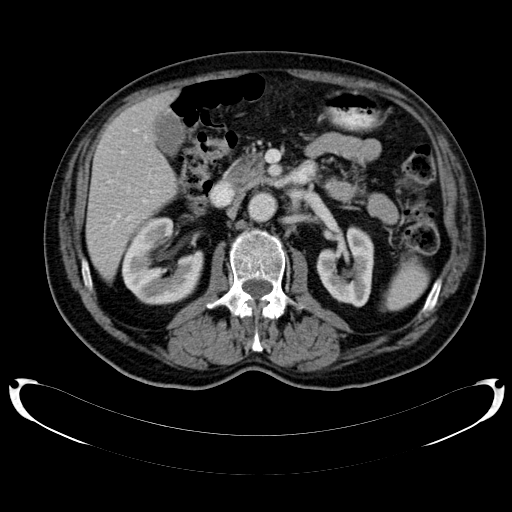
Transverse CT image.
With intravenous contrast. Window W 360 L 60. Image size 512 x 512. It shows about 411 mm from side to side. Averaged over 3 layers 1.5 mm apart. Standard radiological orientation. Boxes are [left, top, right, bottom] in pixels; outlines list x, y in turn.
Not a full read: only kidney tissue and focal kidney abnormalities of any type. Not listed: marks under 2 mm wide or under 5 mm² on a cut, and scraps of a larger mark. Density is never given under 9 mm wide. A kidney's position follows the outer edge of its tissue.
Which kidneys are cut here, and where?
Right kidney tissue: outline [160, 217, 166, 217, 172, 220, 173, 232, 170, 239, 159, 244, 150, 252, 150, 267, 152, 269, 164, 267, 166, 270, 166, 274, 160, 277, 160, 278, 172, 277, 178, 269, 178, 261, 183, 256, 192, 255, 197, 250, 201, 250, 203, 252, 204, 257, 202, 271, 193, 293, 181, 301, 173, 304, 145, 303, 126, 287, 122, 274, 123, 263, 127, 250, 134, 238, 149, 220]. Left kidney tissue: outline [352, 227, 356, 227, 367, 233, 373, 245, 373, 271, 371, 278, 371, 291, 366, 304, 361, 307, 339, 301, 333, 297, 323, 285, 317, 269, 317, 260, 321, 251, 325, 249, 332, 249, 336, 256, 334, 262, 335, 271, 340, 276, 345, 278, 349, 283, 350, 283, 354, 279, 355, 262, 346, 240, 348, 230].
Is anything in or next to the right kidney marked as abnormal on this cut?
Yes. Focal lesion of the right kidney, at [144, 287, 153, 297]; seen only at its margin on this cut.
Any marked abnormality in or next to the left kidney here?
No. No focal abnormality is marked in the left kidney on this image.